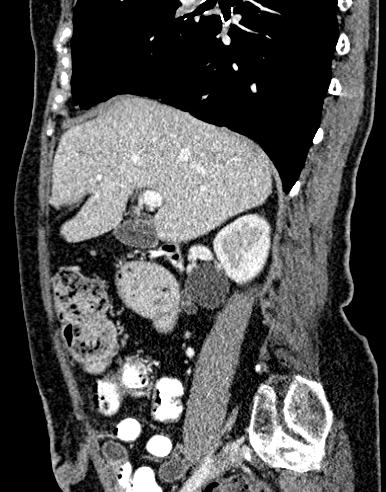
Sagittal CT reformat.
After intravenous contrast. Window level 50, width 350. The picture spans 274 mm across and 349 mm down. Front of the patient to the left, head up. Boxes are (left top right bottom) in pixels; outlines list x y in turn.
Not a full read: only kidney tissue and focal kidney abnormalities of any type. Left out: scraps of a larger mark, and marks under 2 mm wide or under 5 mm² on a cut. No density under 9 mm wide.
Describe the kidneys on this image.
Right kidney tissue: outline (249 213 259 214 269 224 271 228 271 246 269 248 266 263 259 275 249 283 236 283 227 275 220 265 220 261 214 252 214 239 224 227 226 227 238 218).
No abnormality is recorded in the right kidney on this cut.